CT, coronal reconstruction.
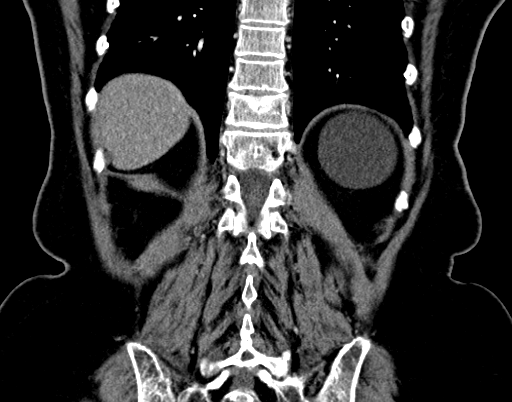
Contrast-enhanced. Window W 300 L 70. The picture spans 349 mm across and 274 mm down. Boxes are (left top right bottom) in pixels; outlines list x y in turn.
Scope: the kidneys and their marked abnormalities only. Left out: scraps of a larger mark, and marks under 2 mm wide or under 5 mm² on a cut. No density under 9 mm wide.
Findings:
No right kidney on this image. No left kidney tissue is outlined on this cut, only the lesion.
| Finding and side | Description | Size on this cut | Attenuation | Position |
|---|---|---|---|---|
| lesion, left kidney | - | 56 x 51 mm | attenuation near 5 HU, close to water in density | outline (347 112 358 112 375 118 393 136 396 148 396 160 394 169 377 186 364 189 352 189 343 187 324 170 320 162 318 155 318 145 321 132 326 122 336 115) |